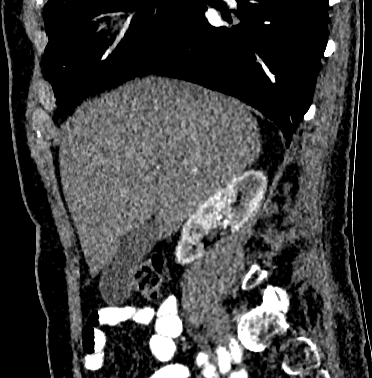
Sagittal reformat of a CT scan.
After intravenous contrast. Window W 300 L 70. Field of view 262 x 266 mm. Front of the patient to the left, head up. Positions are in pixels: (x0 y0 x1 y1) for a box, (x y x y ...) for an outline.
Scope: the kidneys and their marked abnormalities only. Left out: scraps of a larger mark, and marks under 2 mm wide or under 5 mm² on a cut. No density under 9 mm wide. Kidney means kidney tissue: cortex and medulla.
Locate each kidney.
Right kidney tissue: (173 168 270 266).
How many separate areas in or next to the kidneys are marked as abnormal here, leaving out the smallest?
None.
No focal abnormality is marked in the right kidney on this image.